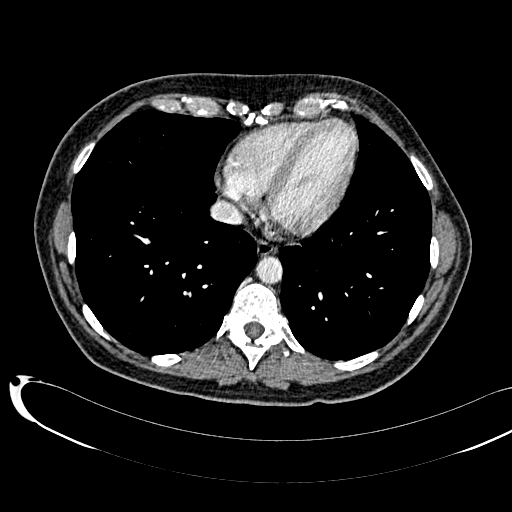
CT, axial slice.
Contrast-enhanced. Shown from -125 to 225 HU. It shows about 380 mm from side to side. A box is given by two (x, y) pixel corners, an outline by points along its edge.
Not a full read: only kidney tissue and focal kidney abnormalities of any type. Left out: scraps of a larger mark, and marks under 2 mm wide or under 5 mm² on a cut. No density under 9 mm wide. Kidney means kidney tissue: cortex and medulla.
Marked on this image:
The slice lies above the level of the kidneys, by roughly 6 cm; no kidney tissue is cut.